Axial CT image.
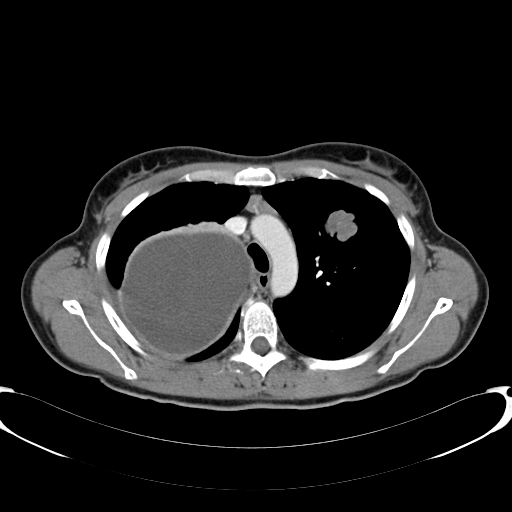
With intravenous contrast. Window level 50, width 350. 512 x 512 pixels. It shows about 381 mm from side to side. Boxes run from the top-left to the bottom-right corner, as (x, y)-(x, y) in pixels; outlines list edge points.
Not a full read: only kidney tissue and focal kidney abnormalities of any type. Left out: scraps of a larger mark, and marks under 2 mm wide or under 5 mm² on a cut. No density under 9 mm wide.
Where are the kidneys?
The slice lies above the level of the kidneys, by about 18 cm; no kidney tissue is cut.
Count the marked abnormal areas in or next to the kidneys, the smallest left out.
None.